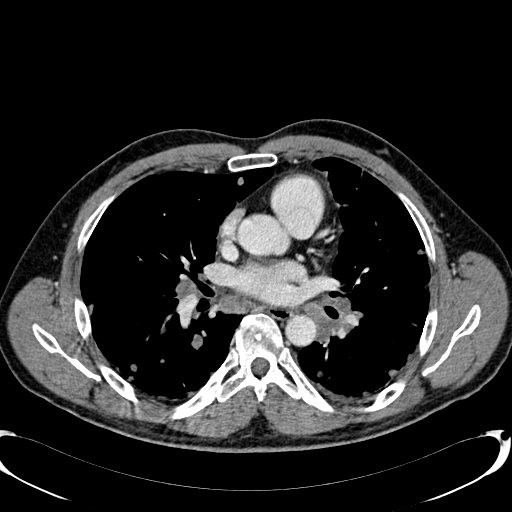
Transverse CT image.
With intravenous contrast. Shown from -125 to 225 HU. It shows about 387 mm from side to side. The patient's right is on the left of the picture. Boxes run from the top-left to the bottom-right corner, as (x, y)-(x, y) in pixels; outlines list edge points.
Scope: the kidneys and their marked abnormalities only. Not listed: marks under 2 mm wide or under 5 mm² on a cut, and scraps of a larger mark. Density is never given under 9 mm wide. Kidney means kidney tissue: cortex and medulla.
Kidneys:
No kidney is on this slice, which lies roughly 12 cm above the level of the kidney.